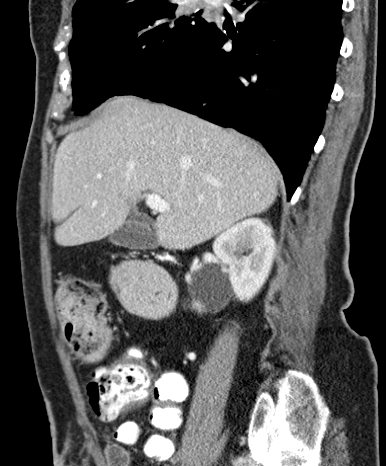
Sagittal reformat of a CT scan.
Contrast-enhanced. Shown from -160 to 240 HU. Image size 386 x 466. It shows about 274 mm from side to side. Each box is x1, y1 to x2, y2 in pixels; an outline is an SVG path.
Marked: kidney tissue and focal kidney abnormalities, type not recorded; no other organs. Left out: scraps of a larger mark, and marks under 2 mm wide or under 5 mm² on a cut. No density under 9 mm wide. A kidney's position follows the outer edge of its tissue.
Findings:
Right kidney x1=211 y1=215 x2=278 y2=301.